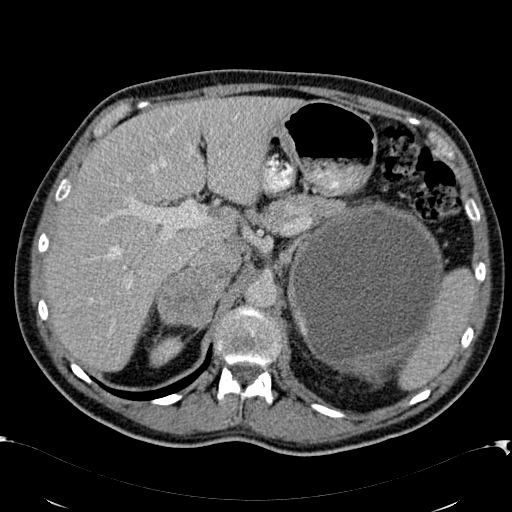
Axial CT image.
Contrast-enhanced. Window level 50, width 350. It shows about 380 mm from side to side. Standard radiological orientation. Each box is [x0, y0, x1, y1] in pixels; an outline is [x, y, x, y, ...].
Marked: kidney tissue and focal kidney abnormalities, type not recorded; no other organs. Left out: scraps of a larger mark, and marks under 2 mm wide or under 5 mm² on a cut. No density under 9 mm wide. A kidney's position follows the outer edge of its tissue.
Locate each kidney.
Right kidney tissue: outline [171, 339, 176, 339, 179, 341, 181, 345, 180, 351, 172, 359, 161, 364, 155, 364, 152, 359, 153, 352, 163, 342], at the level of its upper pole. Left kidney tissue: in two parts, outline [291, 297, 292, 301, 297, 307, 302, 317, 305, 327, 305, 333, 298, 327, 293, 318, 293, 315, 289, 305, 289, 298] and outline [416, 335, 416, 340, 399, 362, 391, 370, 379, 377, 364, 377, 347, 369, 334, 366, 318, 356, 342, 356, 387, 349, 406, 343].
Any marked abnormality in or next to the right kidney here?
No. No focal abnormality is marked in the right kidney on this image.
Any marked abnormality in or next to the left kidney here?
Yes. 124 x 109 mm lesion of the left kidney, outline [363, 207, 394, 208, 422, 224, 434, 235, 439, 246, 440, 253, 439, 286, 436, 298, 424, 327, 407, 343, 388, 349, 365, 353, 333, 357, 320, 356, 314, 352, 306, 336, 302, 318, 291, 299, 290, 289, 297, 261, 298, 251, 303, 242, 307, 238, 320, 230, 325, 225, 347, 212]; attenuation near 15 HU, close to water in density.